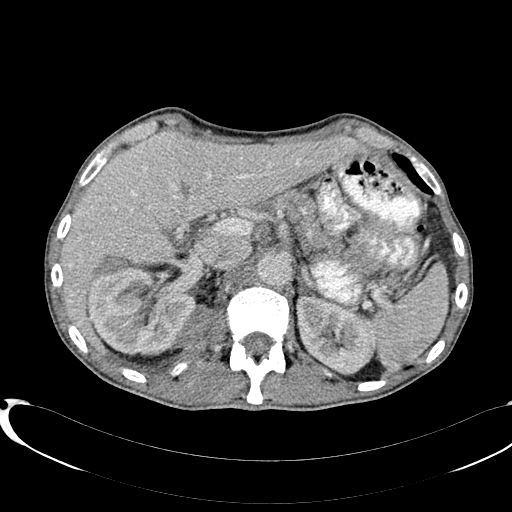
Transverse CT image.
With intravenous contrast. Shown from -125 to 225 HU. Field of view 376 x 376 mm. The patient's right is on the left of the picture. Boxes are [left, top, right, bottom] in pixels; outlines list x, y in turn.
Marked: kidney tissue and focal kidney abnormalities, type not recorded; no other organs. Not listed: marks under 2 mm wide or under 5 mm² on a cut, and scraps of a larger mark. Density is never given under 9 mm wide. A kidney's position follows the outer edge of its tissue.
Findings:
Right kidney [87, 259, 199, 357]. Left kidney [295, 294, 376, 376], at the level of its upper pole.
No focal abnormality is marked in either kidney on this image.